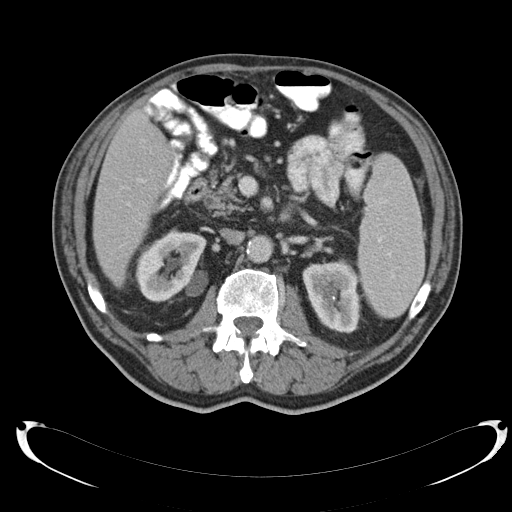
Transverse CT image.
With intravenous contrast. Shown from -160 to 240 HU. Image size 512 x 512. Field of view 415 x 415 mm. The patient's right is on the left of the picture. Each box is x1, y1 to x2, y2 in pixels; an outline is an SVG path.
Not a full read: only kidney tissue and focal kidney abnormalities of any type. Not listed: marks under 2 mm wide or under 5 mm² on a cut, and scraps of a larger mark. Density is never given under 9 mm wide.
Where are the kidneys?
Right kidney tissue: outline M173 231L181 233L198 234V236L206 240V247L193 275L186 285L179 292L168 299L163 301H151L152 300L143 293L139 285L137 273L138 264L141 256L145 253L148 247L155 240Z. Left kidney tissue: outline M340 262L348 264L352 268L354 273L357 275L359 320L357 328L353 332L349 333L334 331L333 329L324 326L320 319L318 318L310 300L308 299L305 281L303 280V271L310 265H321L326 263Z, cut through its upper pole.
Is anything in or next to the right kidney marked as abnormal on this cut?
Yes. 2.2 x 1.4 cm lesion of the right kidney, posteromedial part, at x1=185 y1=270 x2=209 y2=298; about 15 HU inside, near water density.
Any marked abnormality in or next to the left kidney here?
None to list on this cut.